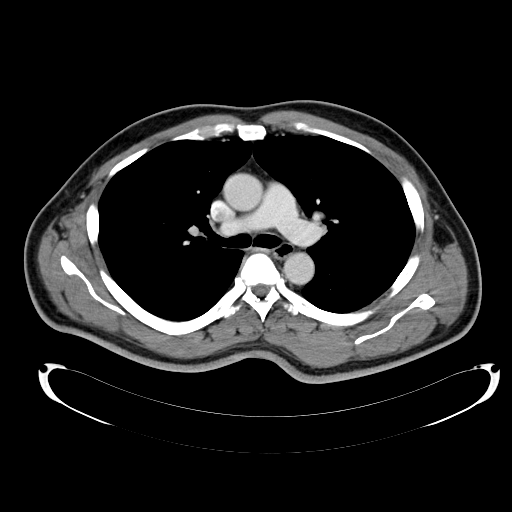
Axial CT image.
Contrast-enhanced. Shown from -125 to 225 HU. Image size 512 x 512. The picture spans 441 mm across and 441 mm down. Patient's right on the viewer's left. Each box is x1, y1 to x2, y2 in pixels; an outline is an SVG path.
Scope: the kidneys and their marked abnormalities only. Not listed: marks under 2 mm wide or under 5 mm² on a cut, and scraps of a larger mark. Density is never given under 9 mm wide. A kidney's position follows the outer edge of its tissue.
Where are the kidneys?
No kidney is on this slice, which lies roughly 15 cm above the level of the kidneys.
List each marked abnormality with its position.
None.